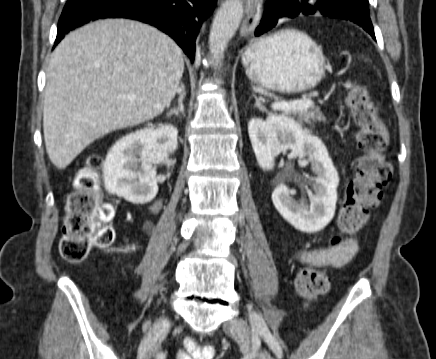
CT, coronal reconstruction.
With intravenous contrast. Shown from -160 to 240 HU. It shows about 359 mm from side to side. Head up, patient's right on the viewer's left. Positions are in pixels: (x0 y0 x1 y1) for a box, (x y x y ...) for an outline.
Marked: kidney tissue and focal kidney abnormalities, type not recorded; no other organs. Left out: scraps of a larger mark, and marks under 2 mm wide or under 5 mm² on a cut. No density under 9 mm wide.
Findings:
Right kidney tissue: outline (158 126 173 126 177 130 177 145 174 151 168 151 166 149 155 149 153 151 152 153 156 155 153 158 156 161 157 177 157 193 155 197 151 202 148 202 146 204 136 204 134 202 129 202 125 198 121 198 116 195 111 195 105 184 103 168 104 162 108 157 111 148 115 145 116 142 129 133 133 133 146 127). Left kidney tissue: outline (271 113 275 113 277 115 283 115 290 118 294 122 297 122 300 126 302 126 306 131 313 133 315 136 319 137 325 144 333 162 333 165 337 169 339 180 337 187 336 209 334 211 332 220 328 223 327 226 316 233 305 233 293 227 277 211 272 200 274 189 277 184 286 184 294 191 293 197 297 202 307 203 310 201 311 195 314 193 315 174 311 169 310 165 303 162 305 156 298 151 285 149 276 156 274 159 273 167 271 169 262 169 259 166 257 158 254 154 248 133 248 122 252 118 261 118 263 120 265 120 269 117).
No abnormality is recorded in either kidney on this cut.